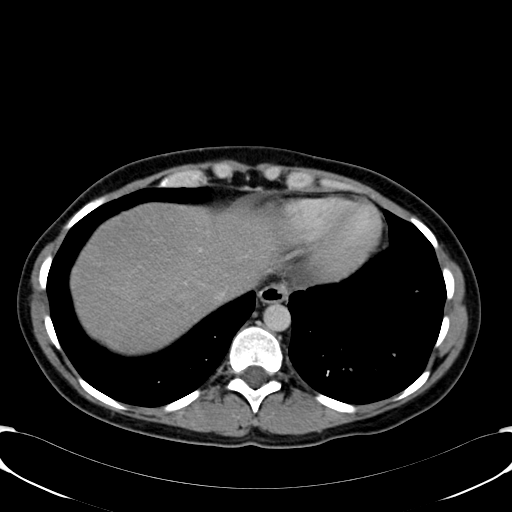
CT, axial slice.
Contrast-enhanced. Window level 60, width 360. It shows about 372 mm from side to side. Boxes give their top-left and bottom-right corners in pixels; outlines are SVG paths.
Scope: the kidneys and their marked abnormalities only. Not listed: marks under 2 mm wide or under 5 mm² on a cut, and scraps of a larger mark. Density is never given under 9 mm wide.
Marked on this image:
The slice lies above the level of the kidneys, by less than 3 cm; no kidney tissue is cut.